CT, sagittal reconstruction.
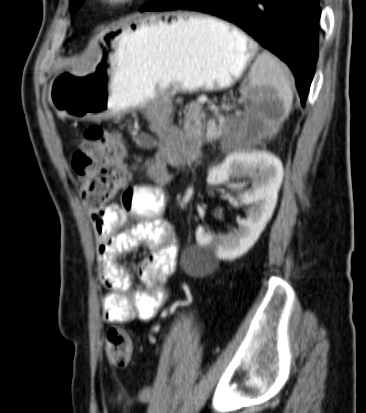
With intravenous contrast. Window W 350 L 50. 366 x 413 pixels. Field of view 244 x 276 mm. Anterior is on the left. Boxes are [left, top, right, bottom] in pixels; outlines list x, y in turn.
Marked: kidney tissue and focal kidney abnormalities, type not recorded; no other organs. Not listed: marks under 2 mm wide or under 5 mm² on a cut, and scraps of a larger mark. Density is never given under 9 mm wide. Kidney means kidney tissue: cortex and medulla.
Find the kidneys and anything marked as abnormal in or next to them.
Left kidney tissue: outline [256, 152, 270, 153, 278, 159, 280, 159, 283, 164, 284, 177, 279, 191, 276, 206, 264, 229, 255, 243, 247, 252, 240, 258, 235, 258, 220, 263, 220, 259, 215, 253, 222, 243, 218, 239, 214, 238, 208, 245, 201, 247, 196, 244, 196, 229, 198, 226, 203, 226, 208, 231, 214, 234, 222, 234, 230, 231, 237, 225, 238, 218, 243, 218, 246, 216, 246, 208, 242, 204, 234, 204, 237, 202, 240, 198, 243, 188, 241, 186, 230, 186, 229, 183, 224, 185, 209, 185, 208, 176, 212, 168, 226, 156, 237, 153].
- The left kidney has a focal abnormality of 32 x 24 mm, anterior lower pole, at [179, 237, 224, 279]; about 5 HU inside, near water density, hypodense to the adjacent parenchyma (105 HU).